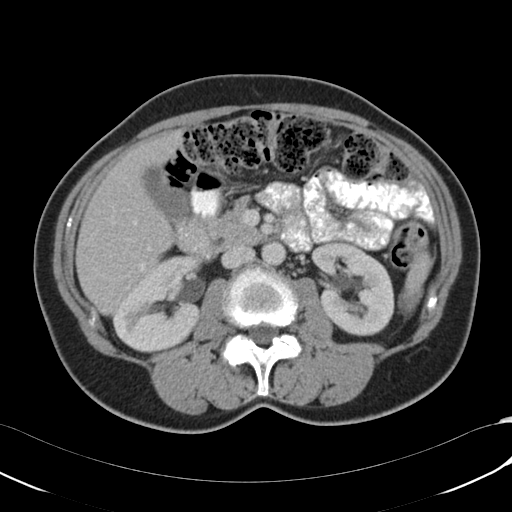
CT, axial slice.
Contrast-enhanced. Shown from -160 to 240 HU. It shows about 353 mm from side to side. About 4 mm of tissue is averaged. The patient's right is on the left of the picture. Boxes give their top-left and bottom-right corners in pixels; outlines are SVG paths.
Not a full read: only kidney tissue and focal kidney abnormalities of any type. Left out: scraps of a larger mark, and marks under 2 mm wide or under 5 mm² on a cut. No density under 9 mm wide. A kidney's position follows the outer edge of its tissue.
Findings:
Right kidney tissue: outline M177 257L196 258L199 260V266L183 277L181 280L182 284L169 297L147 303L145 306V311L151 316L158 314L168 320L180 308L184 306H194L198 309V315L195 324L190 334L184 340L173 346L152 351H140L135 349L117 335L114 325V318L116 313L123 301L124 305L137 288L155 270L168 260Z; the slice crosses its middle third. Left kidney tissue: outline M332 243H344L356 247L373 258L388 272L394 293V310L393 314L388 320L387 325L375 334L359 335L346 331L333 322L327 315L323 307L322 294L326 289L331 288L334 289L339 294V296L345 301V303L350 307L348 311L350 314L352 311H357L359 313V316L362 318L365 316L367 311L366 307L359 302L360 300L358 297V292L364 288L363 282L365 279L362 276H353L351 273H352L349 272L346 268V265L343 263V260L341 258H339L335 263V273L333 276H329L322 271L314 262V250L320 246Z.
No focal abnormality is recorded in either kidney on this cut.